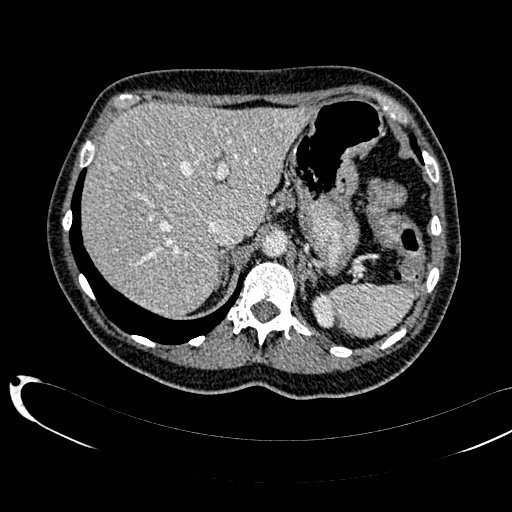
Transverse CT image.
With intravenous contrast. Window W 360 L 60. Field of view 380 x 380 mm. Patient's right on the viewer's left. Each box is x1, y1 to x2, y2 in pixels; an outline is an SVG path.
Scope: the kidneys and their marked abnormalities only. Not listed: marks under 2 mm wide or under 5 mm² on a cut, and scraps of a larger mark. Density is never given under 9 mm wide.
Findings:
This cut lies at the very end of the right kidney. Left kidney tissue: x1=311 y1=295 x2=336 y2=329, at the level of its upper third.
The left kidney shows no marked focal abnormality here.